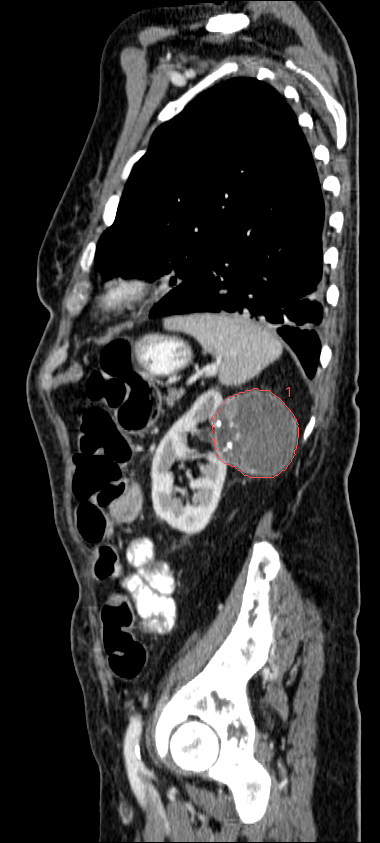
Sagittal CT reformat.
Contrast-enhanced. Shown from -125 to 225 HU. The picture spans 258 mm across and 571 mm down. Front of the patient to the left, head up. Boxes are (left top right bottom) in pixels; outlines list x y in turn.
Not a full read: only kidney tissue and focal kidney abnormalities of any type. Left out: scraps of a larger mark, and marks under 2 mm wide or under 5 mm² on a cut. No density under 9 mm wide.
Left kidney tissue: outline (211 390 217 390 222 396 224 396 227 399 227 402 223 405 224 409 213 417 217 419 214 426 215 432 212 435 216 439 216 446 219 448 217 452 220 454 220 457 225 462 229 463 227 469 228 473 225 475 223 491 221 493 220 500 218 502 216 510 212 515 211 520 203 531 195 536 186 536 181 531 177 531 167 525 155 513 152 500 153 460 157 453 157 449 160 443 172 425 192 407 205 392 209 392).
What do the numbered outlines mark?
1. Abnormality of the left kidney, posterior part, 61 x 56 mm, about 35 HU inside, darker than the nearby kidney tissue (about 90 HU), with spots above 300 HU.